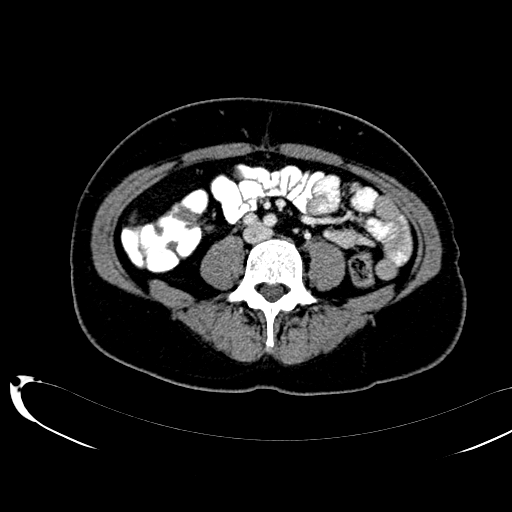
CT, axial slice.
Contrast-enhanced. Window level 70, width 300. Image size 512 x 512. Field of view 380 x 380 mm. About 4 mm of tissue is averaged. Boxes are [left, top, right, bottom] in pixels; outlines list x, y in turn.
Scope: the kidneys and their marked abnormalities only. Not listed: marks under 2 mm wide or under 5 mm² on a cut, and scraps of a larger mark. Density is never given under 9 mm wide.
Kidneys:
This slice is less than 3 cm below the level of the kidneys and shows no kidney.